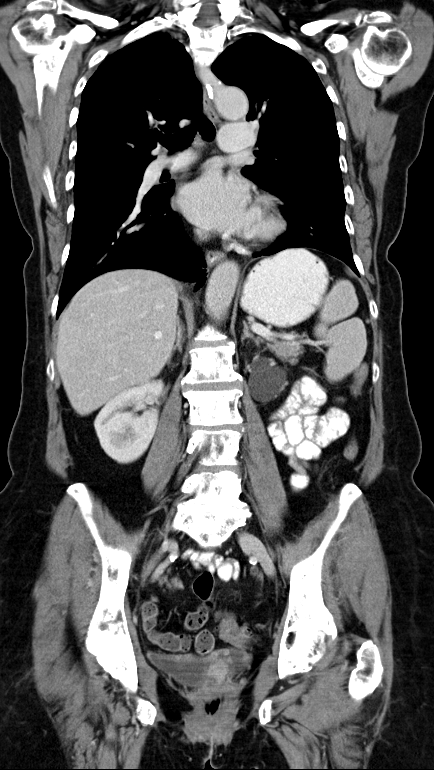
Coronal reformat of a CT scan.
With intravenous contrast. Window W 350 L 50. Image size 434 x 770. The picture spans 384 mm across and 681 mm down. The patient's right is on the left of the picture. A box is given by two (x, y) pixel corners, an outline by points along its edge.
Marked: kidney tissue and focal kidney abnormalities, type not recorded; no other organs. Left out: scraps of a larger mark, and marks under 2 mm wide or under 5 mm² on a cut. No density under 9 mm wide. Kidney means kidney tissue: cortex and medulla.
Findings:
Right kidney tissue: outline (158, 381) (162, 382) (163, 390) (156, 401) (150, 402) (147, 398) (146, 398) (140, 403) (131, 406) (127, 410) (135, 418) (137, 419) (151, 408) (156, 409) (157, 422) (153, 437) (149, 445) (145, 452) (137, 460) (129, 463) (116, 461) (104, 450) (95, 431) (94, 421) (103, 407) (120, 393) (142, 384). Only the very edge of the left kidney is cut.
No focal abnormality is marked in the right kidney on this image.